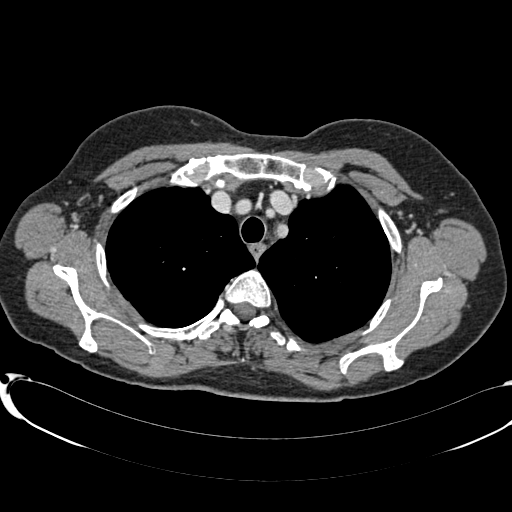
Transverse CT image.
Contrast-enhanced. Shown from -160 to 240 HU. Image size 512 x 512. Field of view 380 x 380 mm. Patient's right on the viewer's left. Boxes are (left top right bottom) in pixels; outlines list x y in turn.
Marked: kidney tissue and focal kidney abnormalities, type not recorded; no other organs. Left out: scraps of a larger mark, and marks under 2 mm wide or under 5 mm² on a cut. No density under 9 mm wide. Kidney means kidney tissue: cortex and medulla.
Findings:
No kidney is on this slice, which lies roughly 25 cm above the level of the kidneys.